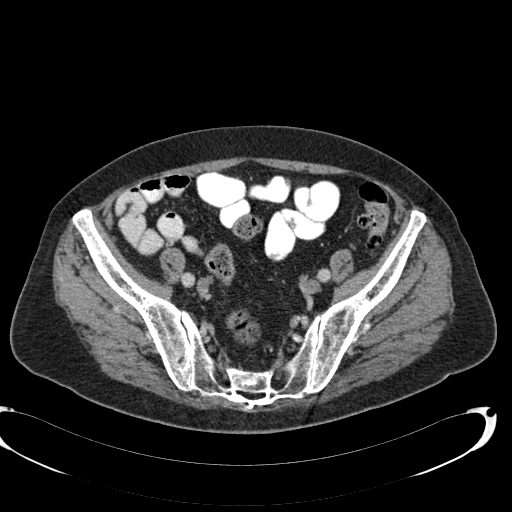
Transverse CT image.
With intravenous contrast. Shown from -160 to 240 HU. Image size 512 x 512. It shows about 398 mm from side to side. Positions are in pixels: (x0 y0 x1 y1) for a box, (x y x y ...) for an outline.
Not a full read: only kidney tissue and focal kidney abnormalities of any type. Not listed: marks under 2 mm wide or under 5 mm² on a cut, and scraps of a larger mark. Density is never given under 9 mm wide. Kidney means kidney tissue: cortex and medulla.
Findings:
No kidney is on this slice, which lies roughly 12 cm below the level of the kidneys.